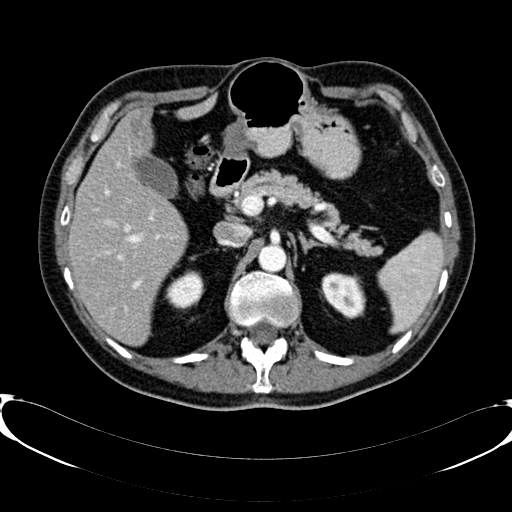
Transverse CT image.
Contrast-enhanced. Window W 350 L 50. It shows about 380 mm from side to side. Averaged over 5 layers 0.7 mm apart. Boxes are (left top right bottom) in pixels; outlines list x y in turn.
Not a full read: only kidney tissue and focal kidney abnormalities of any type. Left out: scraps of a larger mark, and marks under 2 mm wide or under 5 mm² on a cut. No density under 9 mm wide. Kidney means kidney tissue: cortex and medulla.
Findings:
Right kidney tissue: (166 272 204 309), at the level of its upper pole. Left kidney (320 272 366 320), at the level of its upper pole.
No focal lesion is recorded in either kidney on this cut.